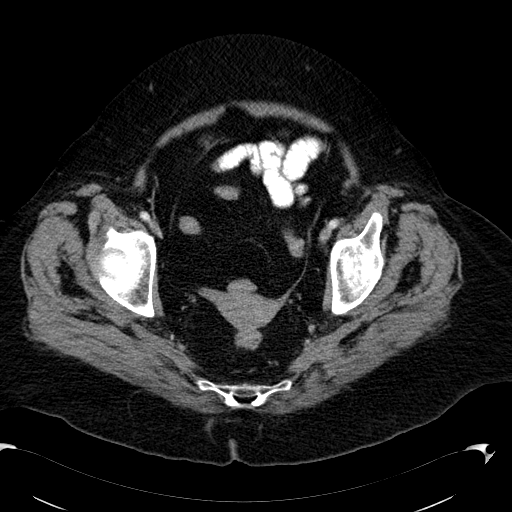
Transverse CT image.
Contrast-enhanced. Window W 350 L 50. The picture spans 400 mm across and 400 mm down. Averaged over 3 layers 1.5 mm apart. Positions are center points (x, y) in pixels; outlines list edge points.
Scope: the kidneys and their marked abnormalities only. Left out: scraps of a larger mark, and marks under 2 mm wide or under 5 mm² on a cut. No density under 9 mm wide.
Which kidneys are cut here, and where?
This slice is roughly 15 cm below the level of the kidneys and shows no kidney.
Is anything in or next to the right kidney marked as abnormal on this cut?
No.
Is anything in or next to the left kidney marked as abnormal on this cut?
No.